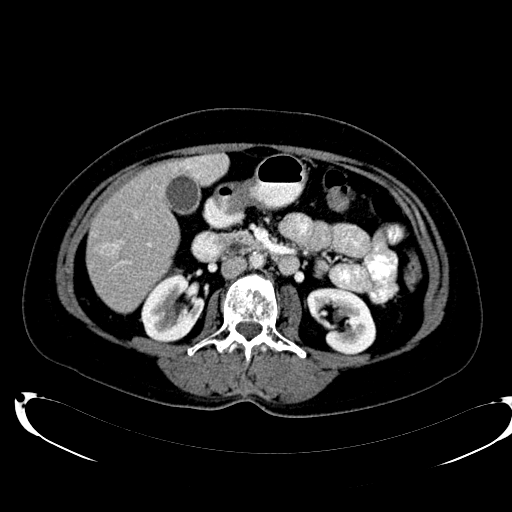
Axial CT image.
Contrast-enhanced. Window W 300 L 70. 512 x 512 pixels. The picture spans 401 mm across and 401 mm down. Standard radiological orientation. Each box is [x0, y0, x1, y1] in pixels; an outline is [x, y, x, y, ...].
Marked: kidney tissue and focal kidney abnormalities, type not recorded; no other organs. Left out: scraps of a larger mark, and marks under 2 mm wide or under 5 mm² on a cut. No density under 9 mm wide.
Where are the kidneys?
Right kidney tissue: [140, 273, 206, 343]. The left renal parenchyma is at [305, 287, 378, 356].
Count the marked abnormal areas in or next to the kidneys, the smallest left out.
None.
No lesion is recorded in either kidney on this cut.